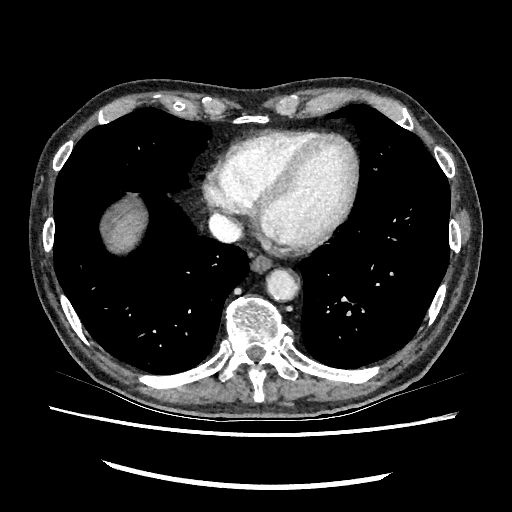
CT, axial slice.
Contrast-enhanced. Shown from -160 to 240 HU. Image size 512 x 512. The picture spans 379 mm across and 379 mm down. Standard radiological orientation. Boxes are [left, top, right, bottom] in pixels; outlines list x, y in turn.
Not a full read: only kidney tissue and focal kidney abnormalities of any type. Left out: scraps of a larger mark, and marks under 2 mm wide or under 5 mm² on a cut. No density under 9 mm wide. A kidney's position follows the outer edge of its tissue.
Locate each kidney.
No kidney is on this slice, which lies about 8 cm above the level of the kidneys.
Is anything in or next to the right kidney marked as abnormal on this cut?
No.
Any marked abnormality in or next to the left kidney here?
No.